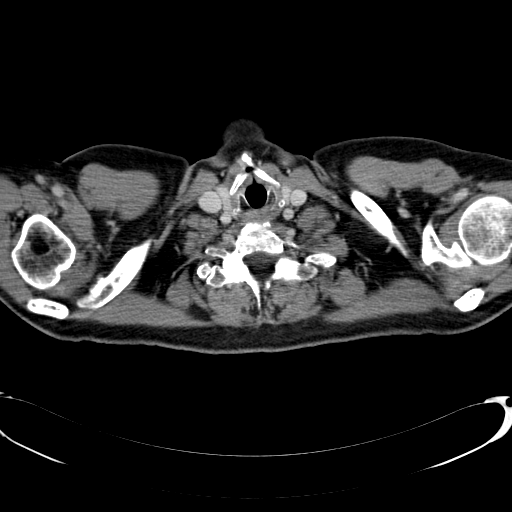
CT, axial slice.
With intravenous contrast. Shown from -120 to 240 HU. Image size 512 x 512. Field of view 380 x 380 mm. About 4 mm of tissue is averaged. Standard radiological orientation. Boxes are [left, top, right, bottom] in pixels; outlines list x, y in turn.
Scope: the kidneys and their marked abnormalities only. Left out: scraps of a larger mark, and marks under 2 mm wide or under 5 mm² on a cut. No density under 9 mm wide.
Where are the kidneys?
No kidney is on this slice, which lies roughly 26 cm above the level of the kidneys.
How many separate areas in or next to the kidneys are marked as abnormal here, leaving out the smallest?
None.